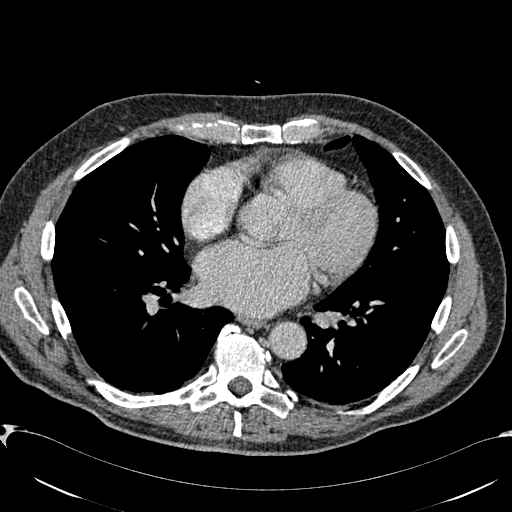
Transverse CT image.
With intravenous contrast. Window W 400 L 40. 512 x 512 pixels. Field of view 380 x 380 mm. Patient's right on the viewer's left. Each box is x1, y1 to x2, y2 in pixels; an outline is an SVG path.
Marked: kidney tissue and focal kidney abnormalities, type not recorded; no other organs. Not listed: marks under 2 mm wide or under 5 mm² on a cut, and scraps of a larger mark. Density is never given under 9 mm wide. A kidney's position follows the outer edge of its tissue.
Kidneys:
The slice lies above the level of the kidney, by about 12 cm; no kidney tissue is cut.